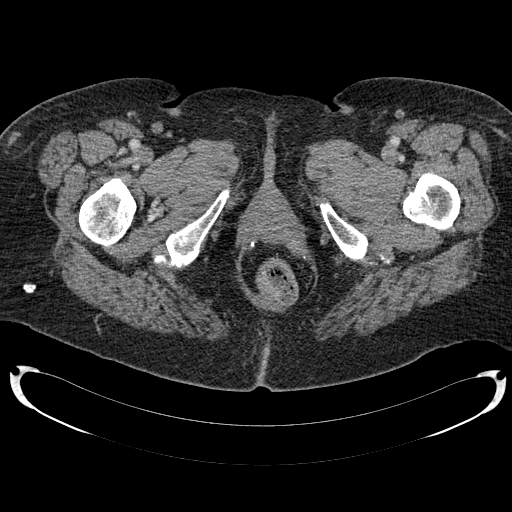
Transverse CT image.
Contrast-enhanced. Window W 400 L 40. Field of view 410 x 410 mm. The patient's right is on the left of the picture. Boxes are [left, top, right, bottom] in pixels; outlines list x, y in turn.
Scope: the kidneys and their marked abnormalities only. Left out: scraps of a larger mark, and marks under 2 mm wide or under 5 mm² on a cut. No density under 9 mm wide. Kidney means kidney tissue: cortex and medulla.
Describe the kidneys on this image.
No kidney is on this slice, which lies roughly 21 cm below the level of the kidney.